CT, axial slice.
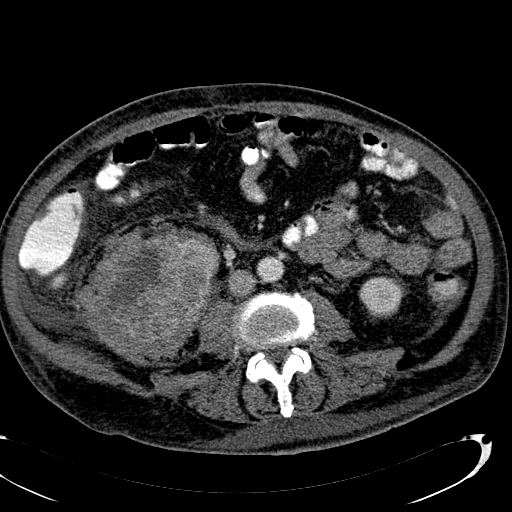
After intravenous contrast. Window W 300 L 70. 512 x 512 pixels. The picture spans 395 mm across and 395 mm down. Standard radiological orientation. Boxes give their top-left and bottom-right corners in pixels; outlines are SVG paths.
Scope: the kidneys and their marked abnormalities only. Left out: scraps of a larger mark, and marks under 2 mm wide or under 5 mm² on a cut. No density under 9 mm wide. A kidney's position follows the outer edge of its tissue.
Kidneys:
No right kidney tissue is outlined on this cut, only the focal abnormality. Left kidney x1=357 y1=275 x2=405 y2=318, cut through its lower pole.
Focal abnormality of the right kidney, 122 x 109 mm, outline M146 226L187 227L207 237L214 242L218 247V262L220 266V274L213 281L214 295L211 306L206 314L205 321L188 335V343L178 352V357L176 359L161 360L150 366L141 367L128 361L107 345L87 334L83 330L75 317L74 296L85 285L88 274L94 264H96L101 257L103 252L102 240L104 236L111 235L114 233H125L129 232L132 229Z; attenuation near 50 HU.
The left kidney shows no marked focal abnormality here.